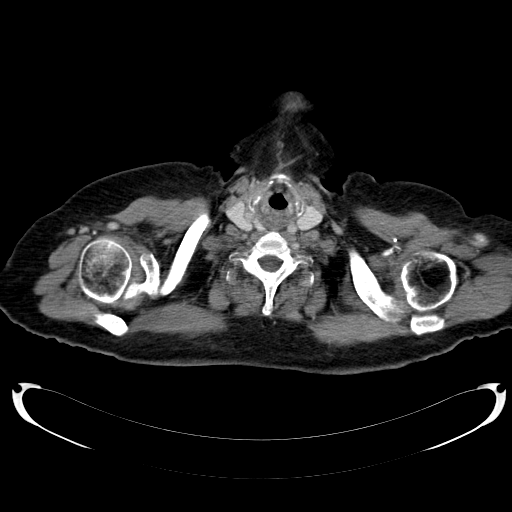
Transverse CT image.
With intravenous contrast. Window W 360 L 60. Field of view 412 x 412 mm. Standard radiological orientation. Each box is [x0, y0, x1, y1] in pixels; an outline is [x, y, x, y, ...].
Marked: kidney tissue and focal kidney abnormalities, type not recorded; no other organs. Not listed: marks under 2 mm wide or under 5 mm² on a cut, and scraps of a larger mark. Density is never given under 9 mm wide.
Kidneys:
This slice is roughly 26 cm above the level of the kidneys and shows no kidney.